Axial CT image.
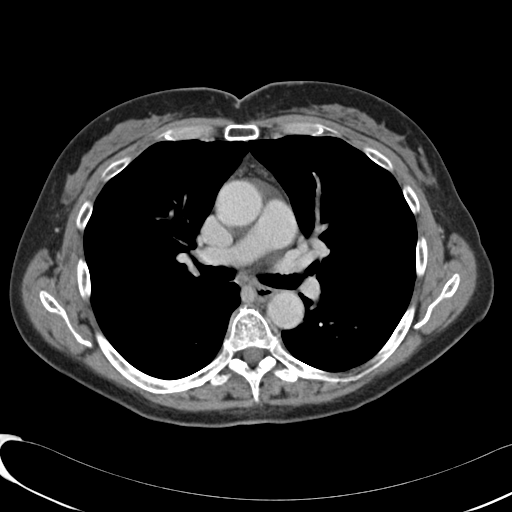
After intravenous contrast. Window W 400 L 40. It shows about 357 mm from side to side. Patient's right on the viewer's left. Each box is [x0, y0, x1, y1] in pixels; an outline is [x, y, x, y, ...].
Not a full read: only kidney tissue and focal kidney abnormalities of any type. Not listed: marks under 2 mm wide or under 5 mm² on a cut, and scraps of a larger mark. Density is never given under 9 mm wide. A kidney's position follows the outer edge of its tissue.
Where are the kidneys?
This slice is about 15 cm above the level of the kidneys and shows no kidney.
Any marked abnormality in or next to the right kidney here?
No.
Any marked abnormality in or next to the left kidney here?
No.